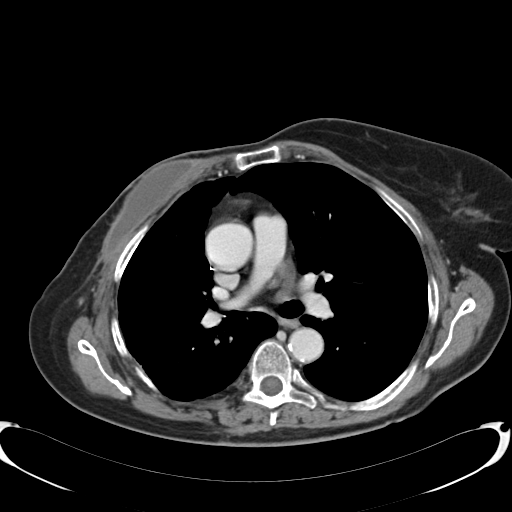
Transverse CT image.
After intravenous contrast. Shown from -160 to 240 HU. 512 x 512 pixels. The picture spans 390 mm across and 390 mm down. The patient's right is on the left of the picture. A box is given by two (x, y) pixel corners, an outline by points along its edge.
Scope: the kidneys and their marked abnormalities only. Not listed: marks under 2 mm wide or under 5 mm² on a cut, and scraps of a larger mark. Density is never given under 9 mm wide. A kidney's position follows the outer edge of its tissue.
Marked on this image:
The slice lies above the level of the kidney, by about 16 cm; no kidney tissue is cut.